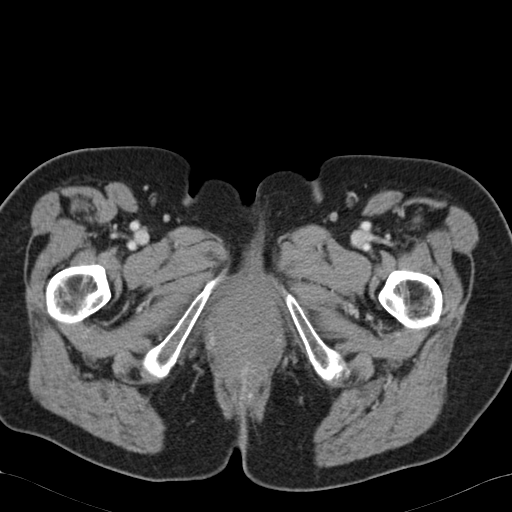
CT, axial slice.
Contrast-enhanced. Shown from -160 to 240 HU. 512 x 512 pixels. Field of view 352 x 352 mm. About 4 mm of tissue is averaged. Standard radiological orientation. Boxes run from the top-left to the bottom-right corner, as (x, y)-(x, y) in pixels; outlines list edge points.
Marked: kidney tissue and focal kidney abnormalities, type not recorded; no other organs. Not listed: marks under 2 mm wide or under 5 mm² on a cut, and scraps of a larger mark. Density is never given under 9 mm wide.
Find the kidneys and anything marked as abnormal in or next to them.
No kidney is on this slice, which lies about 21 cm below the level of the kidney.